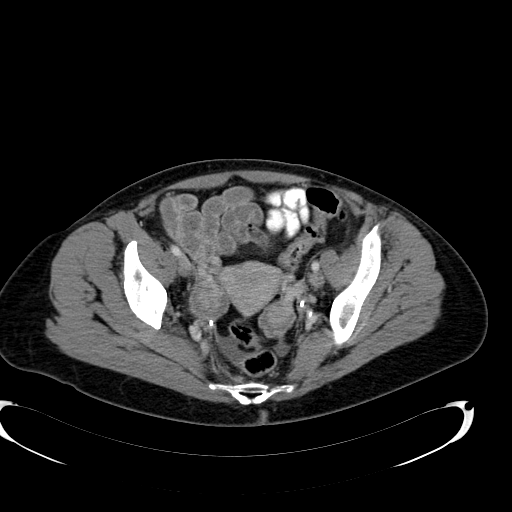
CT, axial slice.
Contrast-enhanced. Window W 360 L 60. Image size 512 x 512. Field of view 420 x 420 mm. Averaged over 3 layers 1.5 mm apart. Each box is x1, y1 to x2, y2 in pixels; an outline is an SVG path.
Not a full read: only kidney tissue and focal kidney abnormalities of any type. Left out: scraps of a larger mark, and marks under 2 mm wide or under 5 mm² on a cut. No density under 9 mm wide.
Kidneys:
No kidney is on this slice, which lies roughly 13 cm below the level of the kidneys.